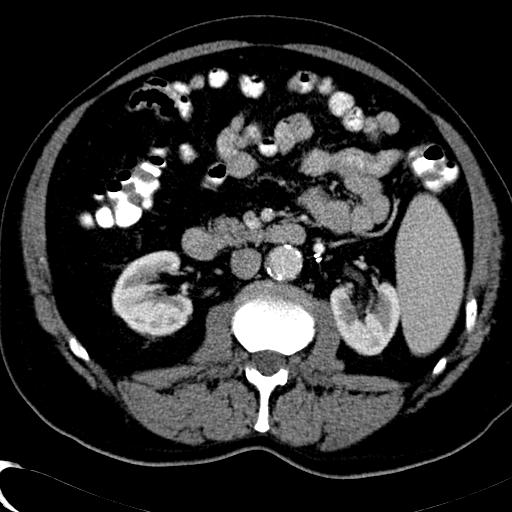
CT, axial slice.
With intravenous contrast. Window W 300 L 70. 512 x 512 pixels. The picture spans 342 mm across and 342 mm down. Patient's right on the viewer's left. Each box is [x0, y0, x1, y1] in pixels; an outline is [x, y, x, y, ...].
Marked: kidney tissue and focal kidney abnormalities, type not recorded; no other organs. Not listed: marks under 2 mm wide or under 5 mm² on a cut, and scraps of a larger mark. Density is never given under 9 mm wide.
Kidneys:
Right kidney tissue: outline [157, 251, 170, 251, 175, 253, 180, 259, 180, 268, 178, 269, 177, 274, 163, 273, 156, 280, 151, 282, 152, 284, 159, 284, 159, 289, 156, 291, 156, 295, 158, 297, 186, 296, 192, 302, 192, 313, 187, 318, 186, 325, 182, 326, 178, 331, 173, 332, 169, 335, 164, 335, 163, 337, 148, 337, 147, 335, 141, 334, 140, 332, 130, 328, 129, 324, 125, 320, 121, 319, 115, 313, 112, 303, 112, 294, 114, 293, 115, 284, 117, 283, 118, 278, 130, 263, 140, 259, 141, 257, 150, 255, 152, 252]; the slice crosses its middle third. Left kidney tissue: outline [385, 281, 391, 284, 397, 294, 400, 307, 400, 320, 390, 341, 379, 351, 381, 353, 376, 355, 360, 354, 360, 352, 350, 346, 343, 339, 335, 322, 334, 314, 332, 312, 330, 294, 337, 287, 347, 287, 353, 299, 353, 302, 356, 305, 357, 314, 362, 319, 374, 306, 376, 302, 377, 290], cut through its middle third.
No focal abnormality is marked in either kidney on this image.